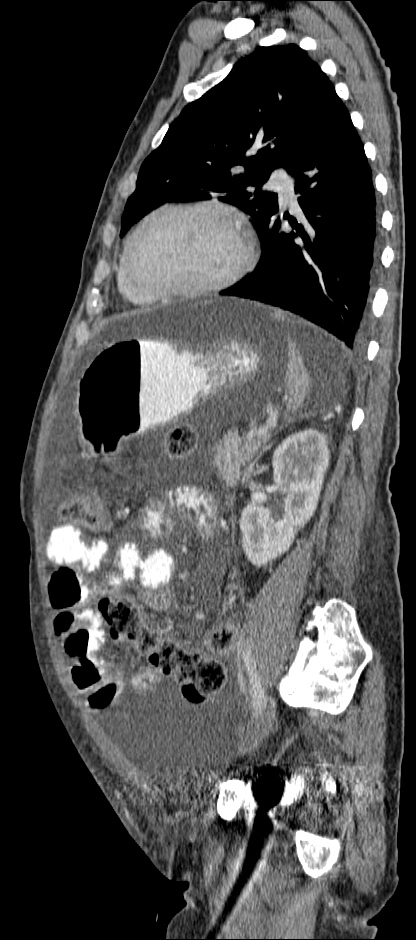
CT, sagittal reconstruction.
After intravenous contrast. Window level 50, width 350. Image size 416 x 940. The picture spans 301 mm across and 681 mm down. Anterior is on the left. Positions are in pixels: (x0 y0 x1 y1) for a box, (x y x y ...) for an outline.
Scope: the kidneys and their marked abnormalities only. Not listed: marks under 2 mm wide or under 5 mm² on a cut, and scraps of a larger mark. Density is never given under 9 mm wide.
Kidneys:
Left kidney tissue: outline (301 431 323 431 327 433 330 443 328 464 324 475 324 480 318 503 312 519 294 540 273 559 271 559 263 565 257 565 251 561 247 555 247 552 242 547 242 531 240 528 241 515 247 505 250 503 260 503 268 509 276 522 278 522 282 518 285 502 283 499 281 486 274 478 274 469 272 460 275 451 281 443 294 433 299 433).
No focal abnormality is marked in the left kidney on this image.